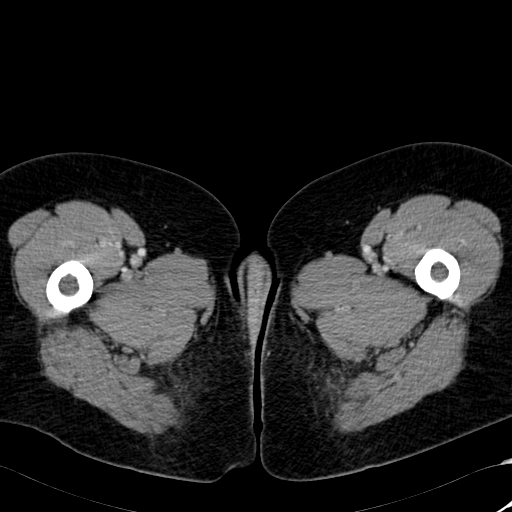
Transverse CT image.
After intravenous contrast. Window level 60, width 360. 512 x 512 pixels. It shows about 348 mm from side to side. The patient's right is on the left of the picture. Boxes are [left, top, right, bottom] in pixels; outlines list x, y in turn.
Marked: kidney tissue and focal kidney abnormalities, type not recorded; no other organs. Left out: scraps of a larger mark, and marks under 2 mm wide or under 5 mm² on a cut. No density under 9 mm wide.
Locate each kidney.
No kidney is on this slice, which lies about 22 cm below the level of the kidneys.
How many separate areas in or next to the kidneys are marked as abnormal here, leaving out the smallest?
None.